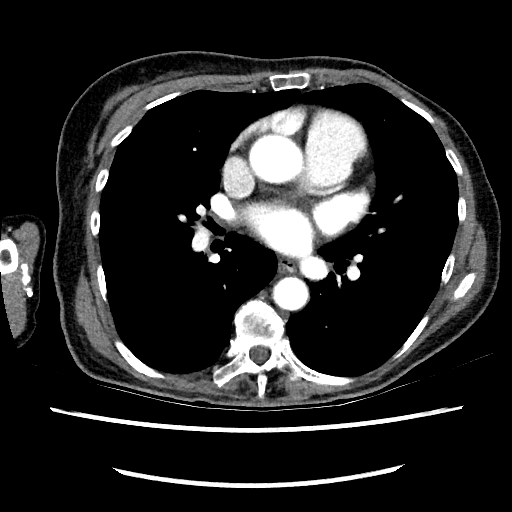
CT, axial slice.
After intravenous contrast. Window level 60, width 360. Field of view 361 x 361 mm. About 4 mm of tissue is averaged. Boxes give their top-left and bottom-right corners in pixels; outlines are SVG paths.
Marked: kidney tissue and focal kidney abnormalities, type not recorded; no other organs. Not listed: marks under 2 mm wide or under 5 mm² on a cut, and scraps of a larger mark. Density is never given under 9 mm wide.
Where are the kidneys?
This slice is roughly 9 cm above the level of the kidneys and shows no kidney.
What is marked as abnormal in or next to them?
None.